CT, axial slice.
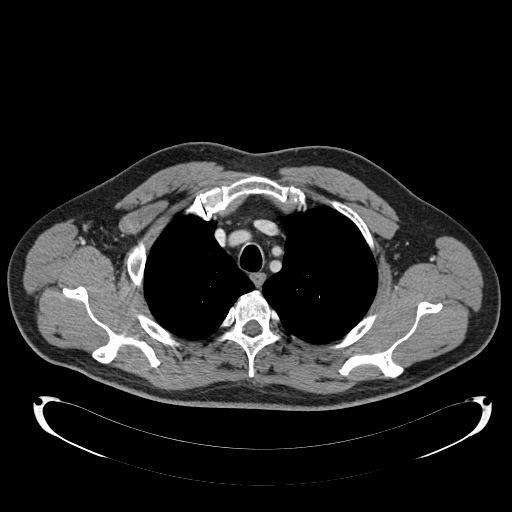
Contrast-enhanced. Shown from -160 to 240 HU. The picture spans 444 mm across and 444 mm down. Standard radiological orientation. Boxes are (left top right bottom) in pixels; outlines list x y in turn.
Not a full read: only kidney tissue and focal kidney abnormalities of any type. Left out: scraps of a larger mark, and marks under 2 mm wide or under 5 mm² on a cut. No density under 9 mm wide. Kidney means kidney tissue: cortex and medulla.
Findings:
This slice is about 25 cm above the level of the kidneys and shows no kidney.